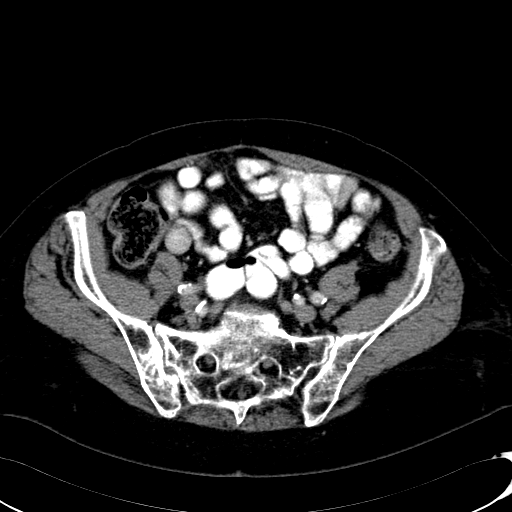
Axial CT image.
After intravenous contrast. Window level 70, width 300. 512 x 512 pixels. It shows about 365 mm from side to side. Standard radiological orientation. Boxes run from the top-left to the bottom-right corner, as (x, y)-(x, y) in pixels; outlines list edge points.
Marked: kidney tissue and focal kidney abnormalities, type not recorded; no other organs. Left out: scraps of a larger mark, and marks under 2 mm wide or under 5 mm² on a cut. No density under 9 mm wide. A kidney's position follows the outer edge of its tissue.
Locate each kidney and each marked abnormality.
The slice lies below the level of the kidneys, by about 6 cm; no kidney tissue is cut.